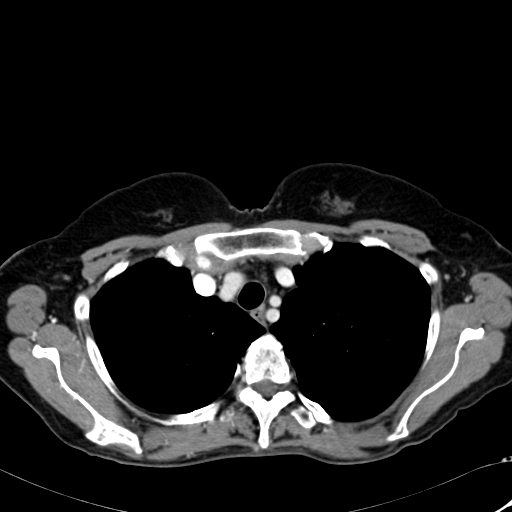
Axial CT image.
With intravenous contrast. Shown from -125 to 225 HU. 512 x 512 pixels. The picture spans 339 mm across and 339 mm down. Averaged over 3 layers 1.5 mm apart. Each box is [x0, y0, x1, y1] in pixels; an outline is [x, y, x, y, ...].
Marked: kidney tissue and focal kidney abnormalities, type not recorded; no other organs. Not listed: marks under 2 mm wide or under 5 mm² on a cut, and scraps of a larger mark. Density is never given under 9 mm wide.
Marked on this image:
No kidney is on this slice, which lies about 22 cm above the level of the kidney.